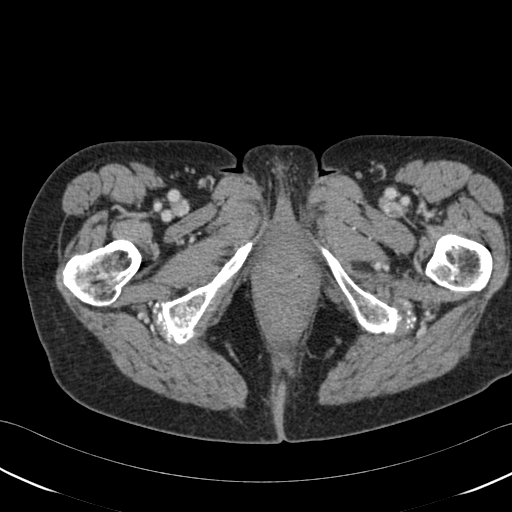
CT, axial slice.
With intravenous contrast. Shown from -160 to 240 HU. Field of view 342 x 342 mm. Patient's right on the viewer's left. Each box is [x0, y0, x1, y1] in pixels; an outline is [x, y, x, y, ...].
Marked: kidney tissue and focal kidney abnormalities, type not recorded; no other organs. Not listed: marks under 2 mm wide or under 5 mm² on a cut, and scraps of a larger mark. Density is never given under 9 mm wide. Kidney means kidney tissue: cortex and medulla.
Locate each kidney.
This slice is about 18 cm below the level of the kidneys and shows no kidney.
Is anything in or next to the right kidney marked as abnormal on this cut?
No.
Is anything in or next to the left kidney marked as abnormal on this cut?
No.